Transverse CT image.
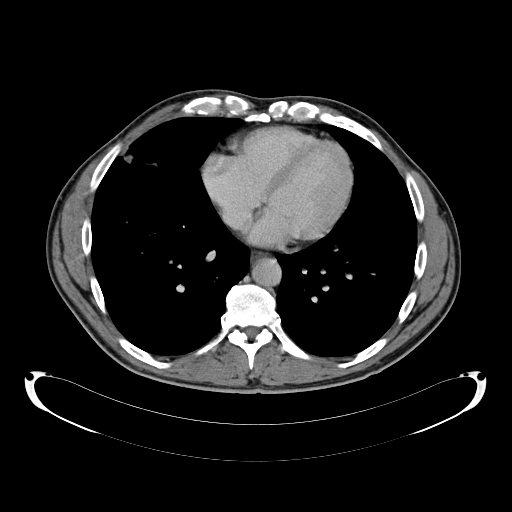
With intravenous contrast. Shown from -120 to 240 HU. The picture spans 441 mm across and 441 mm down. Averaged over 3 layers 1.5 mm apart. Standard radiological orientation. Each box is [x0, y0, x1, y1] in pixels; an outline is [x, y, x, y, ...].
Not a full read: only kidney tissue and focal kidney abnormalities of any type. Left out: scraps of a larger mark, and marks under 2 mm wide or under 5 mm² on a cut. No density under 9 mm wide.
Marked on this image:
No kidney is on this slice, which lies roughly 10 cm above the level of the kidneys.